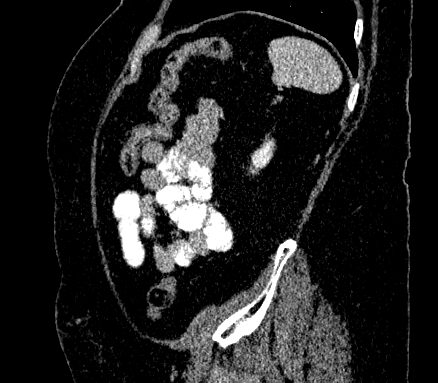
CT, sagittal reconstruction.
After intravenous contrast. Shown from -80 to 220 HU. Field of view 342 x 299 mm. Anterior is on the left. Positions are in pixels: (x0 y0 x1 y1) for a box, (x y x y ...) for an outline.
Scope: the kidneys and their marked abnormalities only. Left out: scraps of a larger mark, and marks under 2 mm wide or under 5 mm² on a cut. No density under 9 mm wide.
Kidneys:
Left kidney tissue: outline (267 141 273 141 274 142 274 152 272 159 269 162 268 165 255 172 254 171 254 166 252 164 252 156).
No focal abnormality is recorded in the left kidney on this cut.